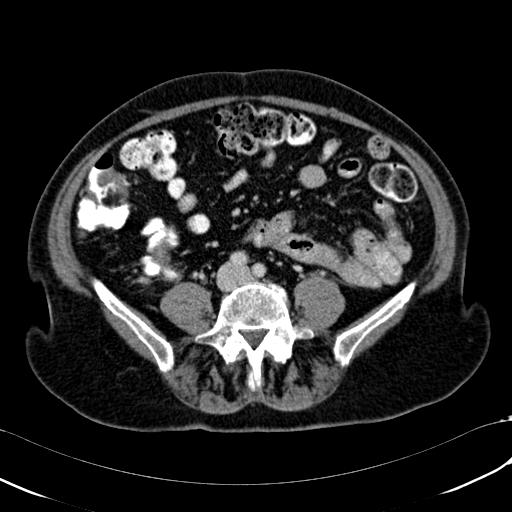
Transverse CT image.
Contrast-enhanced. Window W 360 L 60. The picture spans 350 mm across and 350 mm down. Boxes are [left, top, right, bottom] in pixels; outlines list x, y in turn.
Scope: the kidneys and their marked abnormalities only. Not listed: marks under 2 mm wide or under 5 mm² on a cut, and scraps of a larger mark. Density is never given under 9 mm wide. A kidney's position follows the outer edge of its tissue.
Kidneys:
The slice lies below the level of the kidneys, by less than 3 cm; no kidney tissue is cut.